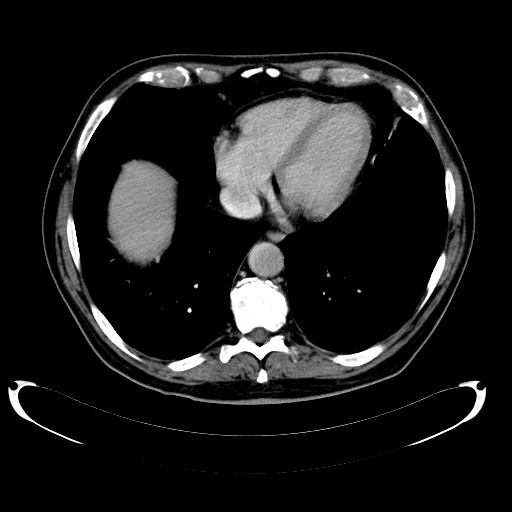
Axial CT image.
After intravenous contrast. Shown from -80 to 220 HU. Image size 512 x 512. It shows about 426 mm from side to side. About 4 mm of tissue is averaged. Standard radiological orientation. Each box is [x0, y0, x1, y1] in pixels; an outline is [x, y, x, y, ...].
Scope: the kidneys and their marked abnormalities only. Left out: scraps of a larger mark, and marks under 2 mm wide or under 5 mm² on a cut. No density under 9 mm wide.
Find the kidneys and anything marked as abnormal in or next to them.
This slice is roughly 6 cm above the level of the kidneys and shows no kidney.